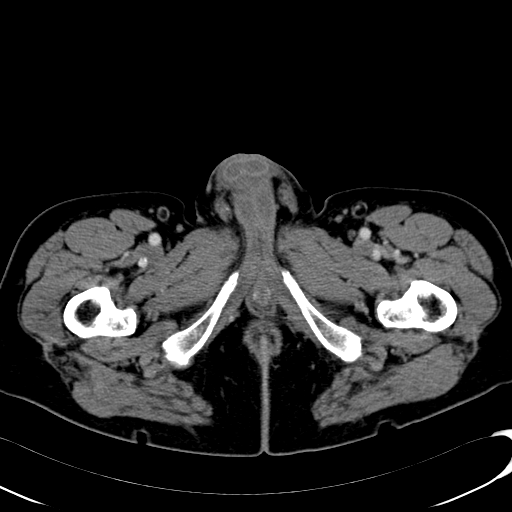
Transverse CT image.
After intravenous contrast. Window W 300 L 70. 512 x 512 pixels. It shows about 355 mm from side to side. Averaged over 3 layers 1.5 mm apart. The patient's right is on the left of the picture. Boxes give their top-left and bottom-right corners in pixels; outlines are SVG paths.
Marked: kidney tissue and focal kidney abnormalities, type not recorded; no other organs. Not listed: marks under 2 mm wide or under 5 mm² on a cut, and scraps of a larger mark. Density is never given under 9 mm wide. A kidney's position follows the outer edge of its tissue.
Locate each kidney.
This slice is roughly 22 cm below the level of the kidneys and shows no kidney.
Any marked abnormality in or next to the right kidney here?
No.
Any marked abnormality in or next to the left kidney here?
No.